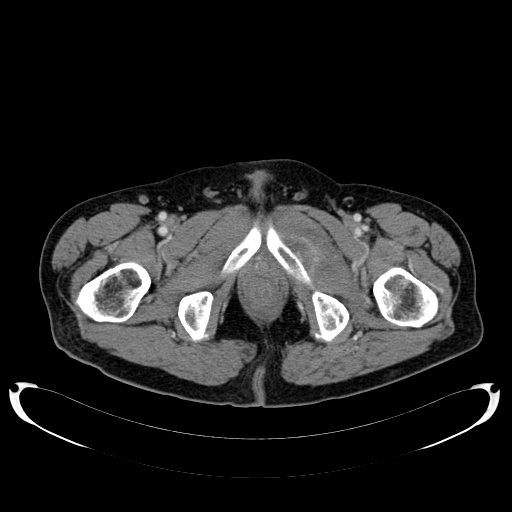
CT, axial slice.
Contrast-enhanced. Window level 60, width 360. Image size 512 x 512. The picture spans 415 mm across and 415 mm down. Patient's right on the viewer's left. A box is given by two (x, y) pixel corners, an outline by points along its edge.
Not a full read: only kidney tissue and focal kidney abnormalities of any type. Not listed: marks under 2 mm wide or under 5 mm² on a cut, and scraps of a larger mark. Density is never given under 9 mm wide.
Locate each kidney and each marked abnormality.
No kidney is on this slice, which lies about 22 cm below the level of the kidneys.